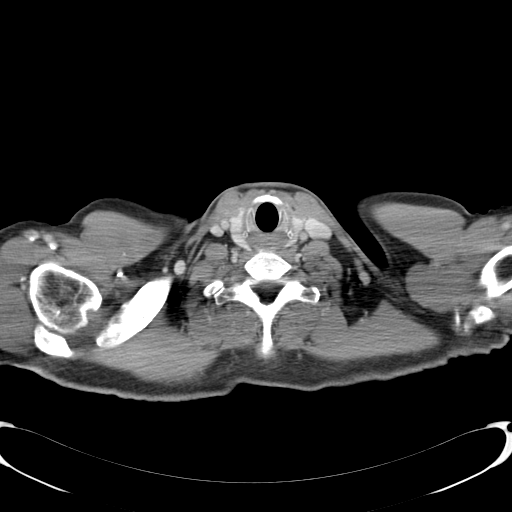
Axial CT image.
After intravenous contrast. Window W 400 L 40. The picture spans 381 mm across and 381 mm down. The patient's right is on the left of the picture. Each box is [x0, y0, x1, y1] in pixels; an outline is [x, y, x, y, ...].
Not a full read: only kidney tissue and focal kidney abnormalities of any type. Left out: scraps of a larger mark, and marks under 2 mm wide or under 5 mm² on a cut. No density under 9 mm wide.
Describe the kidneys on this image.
This slice is about 30 cm above the level of the kidneys and shows no kidney.